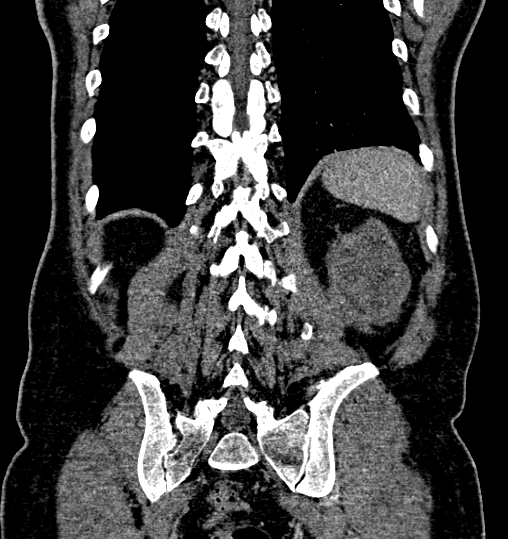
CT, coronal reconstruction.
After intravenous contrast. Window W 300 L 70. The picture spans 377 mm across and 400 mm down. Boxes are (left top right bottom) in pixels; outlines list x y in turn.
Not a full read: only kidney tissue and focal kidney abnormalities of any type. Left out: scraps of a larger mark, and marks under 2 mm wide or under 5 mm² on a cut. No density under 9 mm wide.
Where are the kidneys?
The right kidney is not seen on this cut. Left kidney (328 220 410 325).
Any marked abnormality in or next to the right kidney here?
No.
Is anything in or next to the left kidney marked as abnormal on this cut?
No. No focal abnormality is marked in the left kidney on this image.